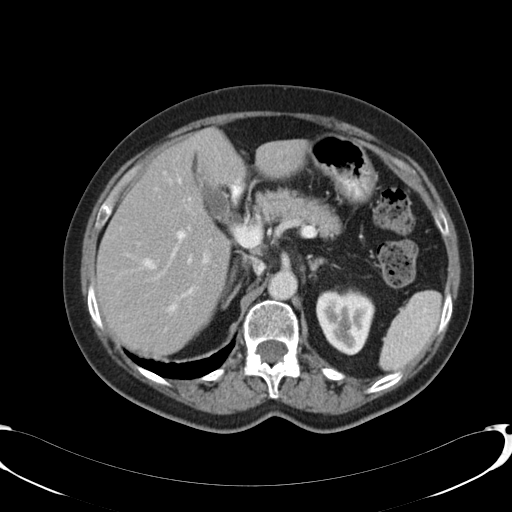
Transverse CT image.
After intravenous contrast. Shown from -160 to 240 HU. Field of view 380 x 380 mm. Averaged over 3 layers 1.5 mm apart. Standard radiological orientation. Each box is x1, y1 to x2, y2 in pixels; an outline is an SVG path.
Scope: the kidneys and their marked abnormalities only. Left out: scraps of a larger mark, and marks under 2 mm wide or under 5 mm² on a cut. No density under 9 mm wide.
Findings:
The right kidney is not seen on this cut. The left renal parenchyma is at x1=314 y1=289 x2=375 y2=357; the slice crosses its upper pole.
The left kidney shows no marked focal lesion here.